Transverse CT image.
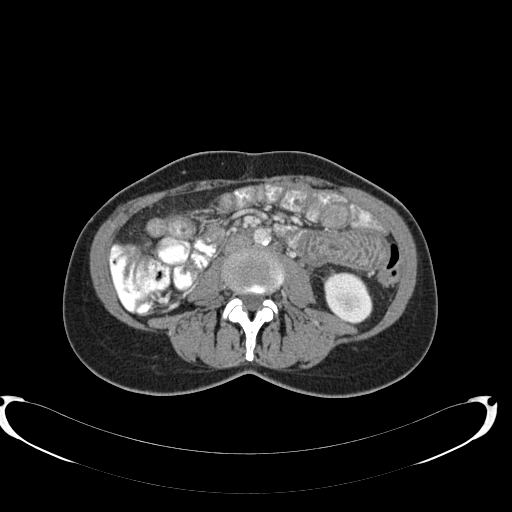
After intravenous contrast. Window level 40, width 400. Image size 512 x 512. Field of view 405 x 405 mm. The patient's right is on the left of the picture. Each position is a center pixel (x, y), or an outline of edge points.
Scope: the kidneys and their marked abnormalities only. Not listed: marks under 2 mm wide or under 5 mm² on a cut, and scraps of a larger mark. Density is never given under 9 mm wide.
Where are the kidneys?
The right kidney is not seen on this cut. Left kidney tissue: outline (338, 273) (351, 274) (359, 278) (367, 290) (370, 299) (371, 310) (364, 320) (354, 323) (346, 321) (339, 317) (326, 303) (326, 292) (324, 287) (325, 282) (333, 275), at the level of its lower pole.
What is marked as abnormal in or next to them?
No focal abnormality is marked in the left kidney on this image.